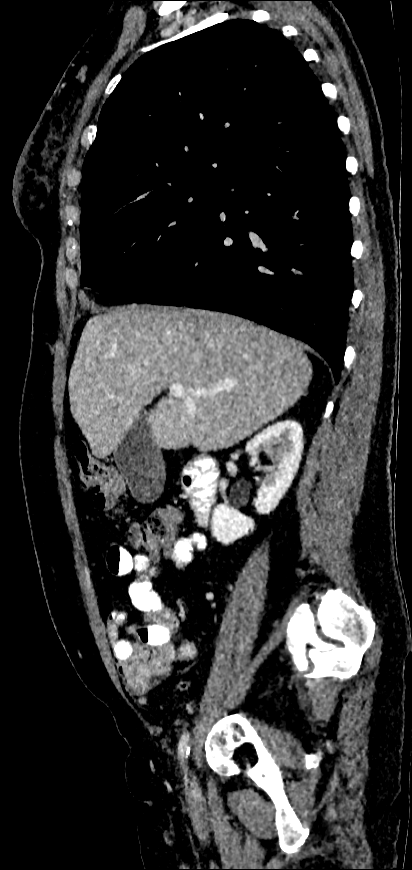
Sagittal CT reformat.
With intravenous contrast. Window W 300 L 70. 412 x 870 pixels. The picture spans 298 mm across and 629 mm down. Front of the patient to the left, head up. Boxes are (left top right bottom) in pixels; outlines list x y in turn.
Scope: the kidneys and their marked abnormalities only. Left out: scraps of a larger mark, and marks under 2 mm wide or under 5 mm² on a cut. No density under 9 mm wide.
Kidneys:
Right kidney tissue: in two parts, outline (221 504 228 505 247 519 253 520 253 524 250 526 247 532 232 540 223 540 216 536 214 529 214 510 216 507) and outline (287 419 292 419 299 423 303 436 303 446 298 469 290 482 288 488 273 508 263 514 259 514 257 509 259 500 259 490 264 481 265 476 272 475 274 471 269 465 267 453 265 451 258 456 258 462 256 464 252 463 251 455 246 451 247 444 263 430).
The right kidney shows no marked abnormality here.